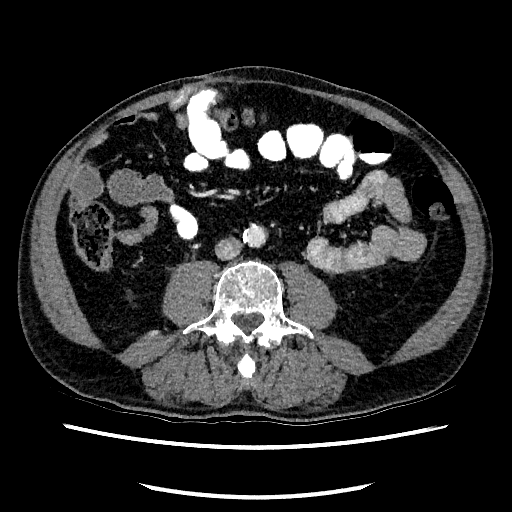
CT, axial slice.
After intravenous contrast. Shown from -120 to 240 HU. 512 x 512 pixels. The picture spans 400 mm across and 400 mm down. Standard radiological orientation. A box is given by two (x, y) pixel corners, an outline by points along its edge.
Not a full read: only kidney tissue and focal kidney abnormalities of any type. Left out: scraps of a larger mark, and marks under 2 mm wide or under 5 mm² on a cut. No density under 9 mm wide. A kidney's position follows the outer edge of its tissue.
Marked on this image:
No kidney is on this slice, which lies less than 3 cm below the level of the kidneys.